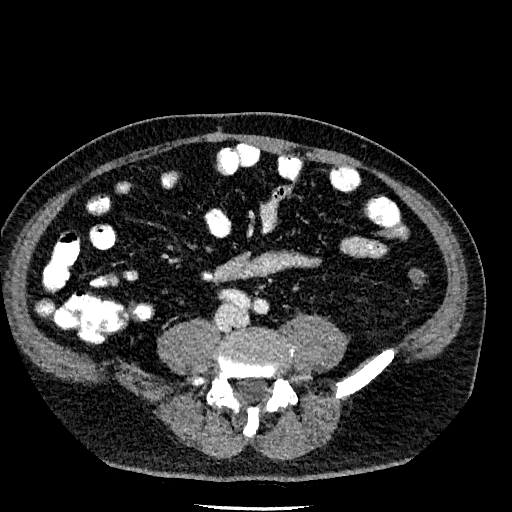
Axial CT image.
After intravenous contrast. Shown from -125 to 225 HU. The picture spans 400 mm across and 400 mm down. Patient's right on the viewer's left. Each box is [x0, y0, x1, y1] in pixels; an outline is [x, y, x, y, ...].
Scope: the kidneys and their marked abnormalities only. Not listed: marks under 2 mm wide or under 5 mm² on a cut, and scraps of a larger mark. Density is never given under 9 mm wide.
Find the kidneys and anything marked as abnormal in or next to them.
This slice is less than 3 cm below the level of the kidney and shows no kidney.